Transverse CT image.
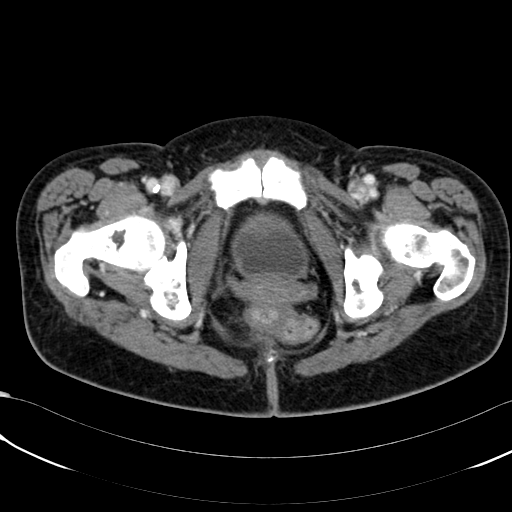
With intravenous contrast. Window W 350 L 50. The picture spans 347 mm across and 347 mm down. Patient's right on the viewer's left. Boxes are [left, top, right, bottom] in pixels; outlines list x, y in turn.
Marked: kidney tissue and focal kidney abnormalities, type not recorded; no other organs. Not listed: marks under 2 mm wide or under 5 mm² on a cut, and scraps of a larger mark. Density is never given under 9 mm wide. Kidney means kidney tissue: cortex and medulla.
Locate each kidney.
This slice is about 16 cm below the level of the kidneys and shows no kidney.
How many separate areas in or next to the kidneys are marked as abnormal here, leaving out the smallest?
None.